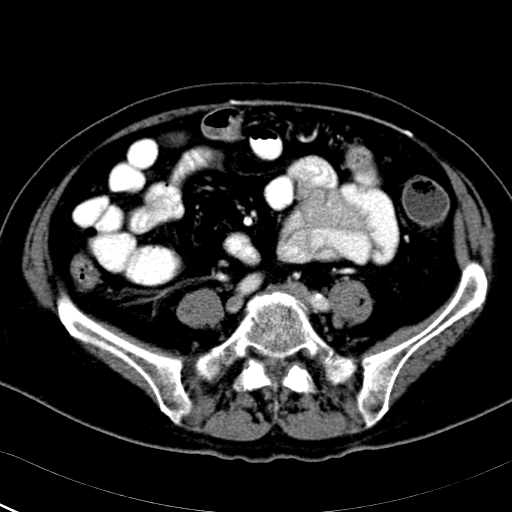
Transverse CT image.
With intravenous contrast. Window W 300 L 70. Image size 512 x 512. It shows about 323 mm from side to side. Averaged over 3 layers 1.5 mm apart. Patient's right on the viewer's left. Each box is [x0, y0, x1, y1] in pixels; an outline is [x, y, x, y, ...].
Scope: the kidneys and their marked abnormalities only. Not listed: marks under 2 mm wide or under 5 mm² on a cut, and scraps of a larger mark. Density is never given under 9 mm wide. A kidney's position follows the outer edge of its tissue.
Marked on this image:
No kidney is on this slice, which lies roughly 4 cm below the level of the kidneys.